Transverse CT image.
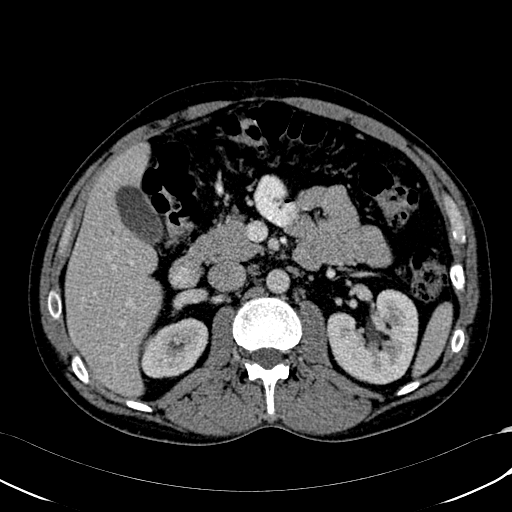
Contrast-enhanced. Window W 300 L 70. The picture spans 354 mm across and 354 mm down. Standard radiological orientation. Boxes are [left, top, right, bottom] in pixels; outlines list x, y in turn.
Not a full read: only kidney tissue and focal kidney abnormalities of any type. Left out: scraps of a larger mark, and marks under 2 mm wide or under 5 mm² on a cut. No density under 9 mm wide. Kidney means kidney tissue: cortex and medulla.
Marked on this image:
Right kidney tissue: [140, 317, 210, 380]; the slice crosses its upper third. Left kidney tissue: [325, 289, 419, 386], at the level of its middle third.
No focal abnormality is marked in either kidney on this image.